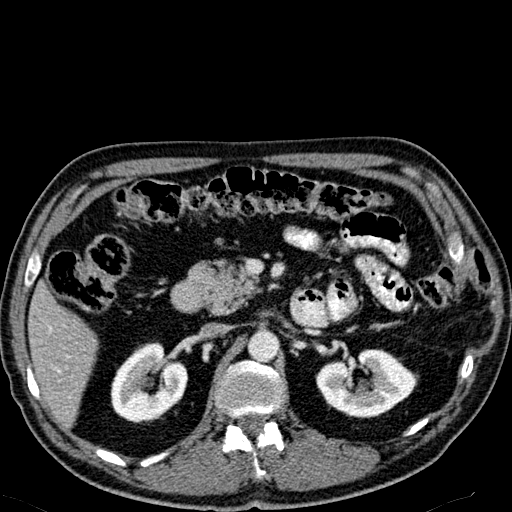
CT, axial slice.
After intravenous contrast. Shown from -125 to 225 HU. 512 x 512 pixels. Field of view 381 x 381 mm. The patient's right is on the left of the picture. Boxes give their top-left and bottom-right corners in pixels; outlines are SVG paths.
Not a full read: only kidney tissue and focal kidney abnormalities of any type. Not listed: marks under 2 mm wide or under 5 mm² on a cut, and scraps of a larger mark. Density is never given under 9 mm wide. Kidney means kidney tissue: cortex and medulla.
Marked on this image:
The right renal parenchyma is at x1=110 y1=342 x2=190 y2=424. Left kidney tissue: x1=315 y1=347 x2=417 y2=419.
No lesion is recorded in either kidney on this cut.